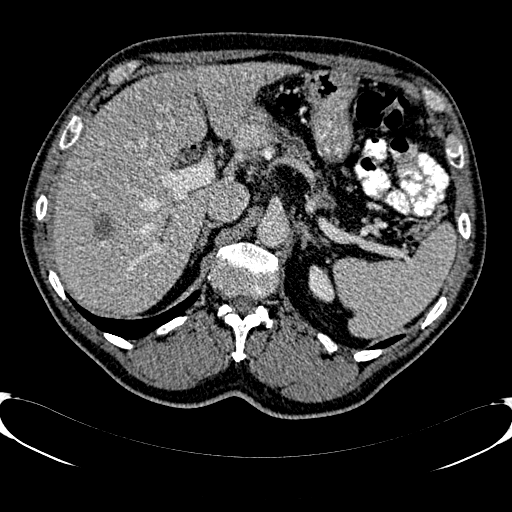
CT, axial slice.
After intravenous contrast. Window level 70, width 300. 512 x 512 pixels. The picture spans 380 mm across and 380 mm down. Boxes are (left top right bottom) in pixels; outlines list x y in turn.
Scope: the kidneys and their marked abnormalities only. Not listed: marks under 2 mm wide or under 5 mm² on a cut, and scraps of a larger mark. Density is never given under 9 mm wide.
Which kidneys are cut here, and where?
The right kidney is not seen on this cut. Left kidney (307 262 335 303); the slice crosses its upper pole.
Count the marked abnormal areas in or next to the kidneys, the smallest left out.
None.
No focal lesion is recorded in the left kidney on this cut.